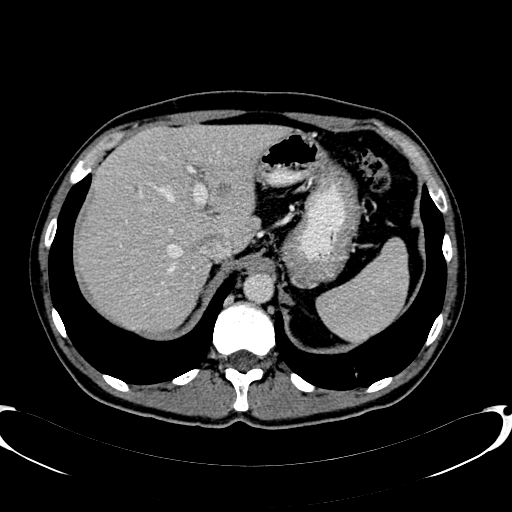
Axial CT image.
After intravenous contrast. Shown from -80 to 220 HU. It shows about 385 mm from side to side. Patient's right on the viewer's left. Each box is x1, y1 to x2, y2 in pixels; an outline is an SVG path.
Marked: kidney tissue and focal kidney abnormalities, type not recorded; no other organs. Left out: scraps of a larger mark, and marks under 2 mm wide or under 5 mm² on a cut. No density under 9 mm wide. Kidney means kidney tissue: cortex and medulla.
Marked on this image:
No kidney is on this slice, which lies less than 3 cm above the level of the kidneys.